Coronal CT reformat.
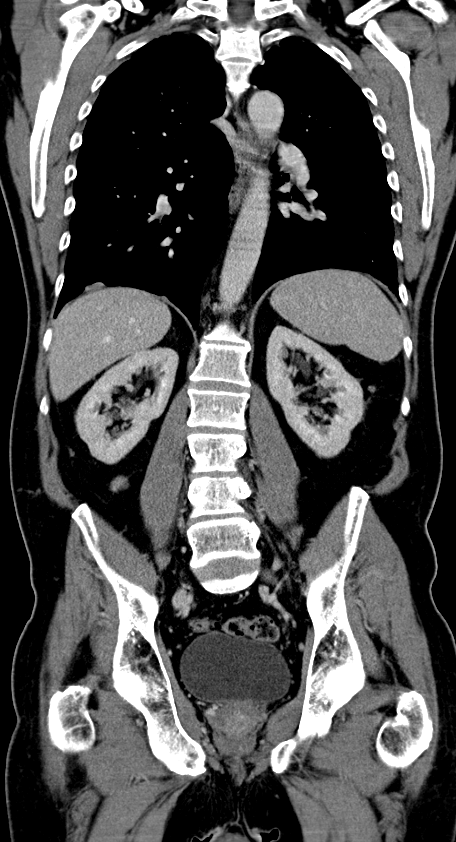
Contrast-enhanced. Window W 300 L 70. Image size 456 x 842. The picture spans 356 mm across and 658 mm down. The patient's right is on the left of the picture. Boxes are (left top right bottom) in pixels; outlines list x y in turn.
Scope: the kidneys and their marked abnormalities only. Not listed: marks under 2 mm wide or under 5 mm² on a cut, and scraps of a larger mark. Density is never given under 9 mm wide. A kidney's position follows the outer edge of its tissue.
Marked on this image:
Right kidney (75 346 181 466). Left kidney (265 323 366 460).
No focal abnormality is marked in the right kidney on this image.